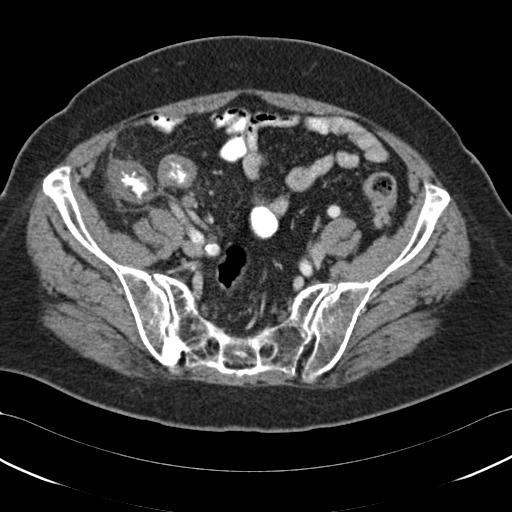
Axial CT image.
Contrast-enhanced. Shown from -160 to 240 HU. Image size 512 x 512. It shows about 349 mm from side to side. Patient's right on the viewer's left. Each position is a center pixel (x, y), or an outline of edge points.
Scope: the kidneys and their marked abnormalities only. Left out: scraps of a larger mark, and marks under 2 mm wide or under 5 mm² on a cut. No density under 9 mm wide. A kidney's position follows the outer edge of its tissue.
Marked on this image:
This slice is roughly 8 cm below the level of the kidneys and shows no kidney.